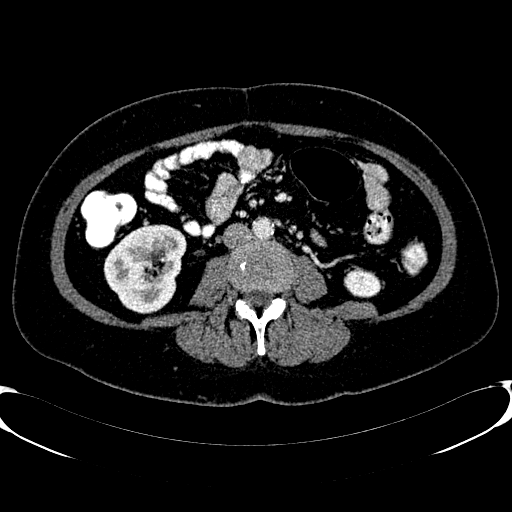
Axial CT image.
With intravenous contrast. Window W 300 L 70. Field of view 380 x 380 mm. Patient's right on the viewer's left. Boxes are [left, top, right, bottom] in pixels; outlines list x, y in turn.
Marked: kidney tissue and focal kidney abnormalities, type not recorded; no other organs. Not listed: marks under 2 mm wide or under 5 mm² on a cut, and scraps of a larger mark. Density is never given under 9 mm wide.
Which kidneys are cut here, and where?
Right kidney tissue: outline [156, 224, 170, 225, 182, 231, 187, 240, 187, 250, 182, 259, 182, 269, 175, 278, 176, 292, 174, 296, 161, 310, 153, 314, 143, 315, 134, 312, 125, 307, 121, 303, 107, 282, 107, 279, 104, 274, 104, 264, 109, 252, 117, 243, 128, 234, 141, 227]. The left renal fossa holds no kidney.
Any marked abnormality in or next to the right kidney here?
No. The right kidney shows no marked focal abnormality here.
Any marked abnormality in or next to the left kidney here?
No.